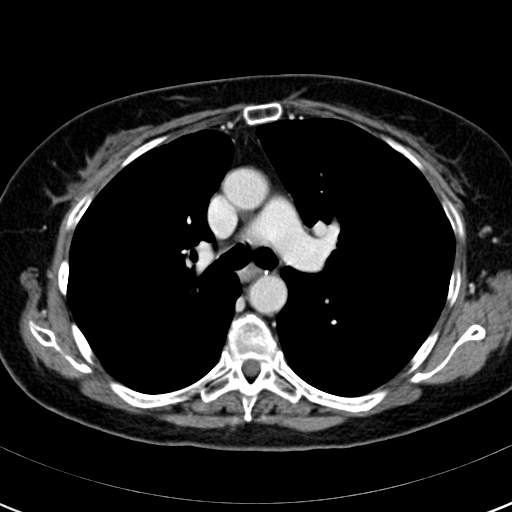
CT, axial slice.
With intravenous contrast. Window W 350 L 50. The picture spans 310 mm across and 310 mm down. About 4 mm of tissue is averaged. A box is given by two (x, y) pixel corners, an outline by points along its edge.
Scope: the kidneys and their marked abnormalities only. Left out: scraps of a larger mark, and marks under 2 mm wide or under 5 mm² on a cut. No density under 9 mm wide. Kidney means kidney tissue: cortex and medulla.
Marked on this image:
This slice is about 15 cm above the level of the kidneys and shows no kidney.